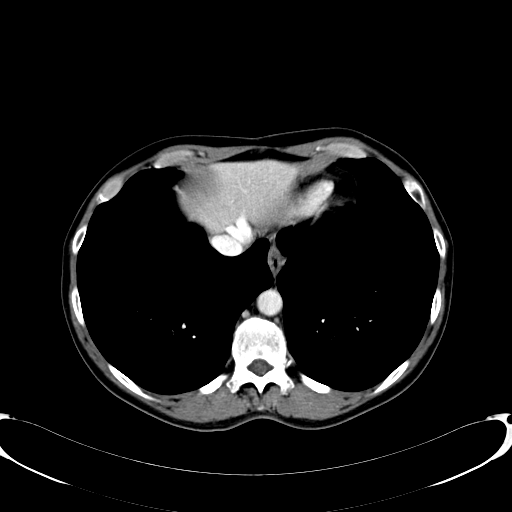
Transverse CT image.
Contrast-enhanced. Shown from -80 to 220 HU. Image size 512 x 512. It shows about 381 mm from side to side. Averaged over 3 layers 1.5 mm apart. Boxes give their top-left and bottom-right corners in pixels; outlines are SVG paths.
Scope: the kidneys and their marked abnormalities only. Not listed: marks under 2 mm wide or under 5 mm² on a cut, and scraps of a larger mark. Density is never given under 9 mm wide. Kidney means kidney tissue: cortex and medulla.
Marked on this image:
No kidney is on this slice, which lies about 4 cm above the level of the kidneys.